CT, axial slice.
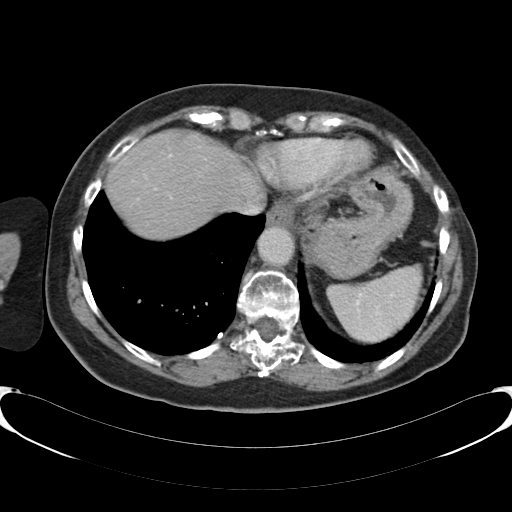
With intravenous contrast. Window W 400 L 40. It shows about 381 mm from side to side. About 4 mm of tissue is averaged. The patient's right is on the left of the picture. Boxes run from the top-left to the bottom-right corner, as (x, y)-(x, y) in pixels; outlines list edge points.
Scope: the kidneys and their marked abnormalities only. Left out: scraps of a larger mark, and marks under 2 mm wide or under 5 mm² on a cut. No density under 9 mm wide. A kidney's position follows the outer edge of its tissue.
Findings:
The slice lies above the level of the kidneys, by less than 3 cm; no kidney tissue is cut.